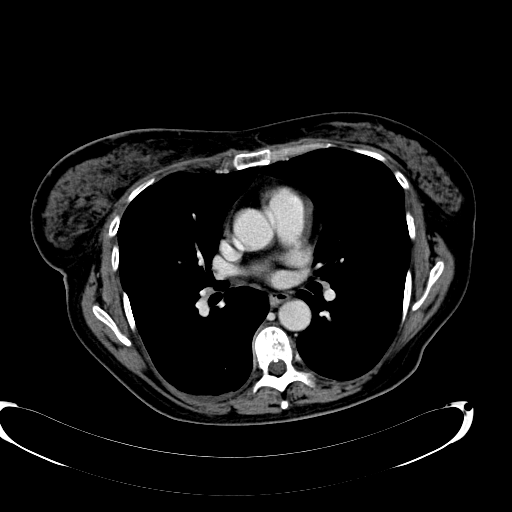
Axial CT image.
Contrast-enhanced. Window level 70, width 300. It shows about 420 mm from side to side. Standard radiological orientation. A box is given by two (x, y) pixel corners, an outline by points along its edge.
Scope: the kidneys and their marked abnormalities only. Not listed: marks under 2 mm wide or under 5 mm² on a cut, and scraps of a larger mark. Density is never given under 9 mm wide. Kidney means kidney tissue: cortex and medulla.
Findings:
The slice lies above the level of the kidneys, by about 12 cm; no kidney tissue is cut.